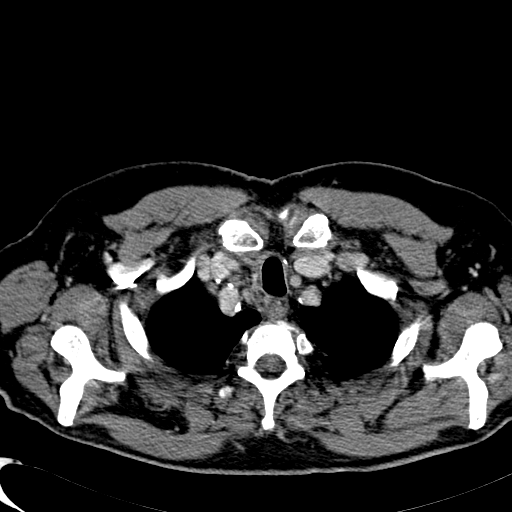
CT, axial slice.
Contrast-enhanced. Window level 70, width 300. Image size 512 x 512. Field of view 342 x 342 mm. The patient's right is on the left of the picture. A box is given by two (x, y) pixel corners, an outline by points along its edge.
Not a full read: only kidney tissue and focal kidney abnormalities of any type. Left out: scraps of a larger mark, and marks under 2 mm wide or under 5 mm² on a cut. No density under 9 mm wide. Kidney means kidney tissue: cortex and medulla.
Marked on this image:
This slice is roughly 25 cm above the level of the kidneys and shows no kidney.